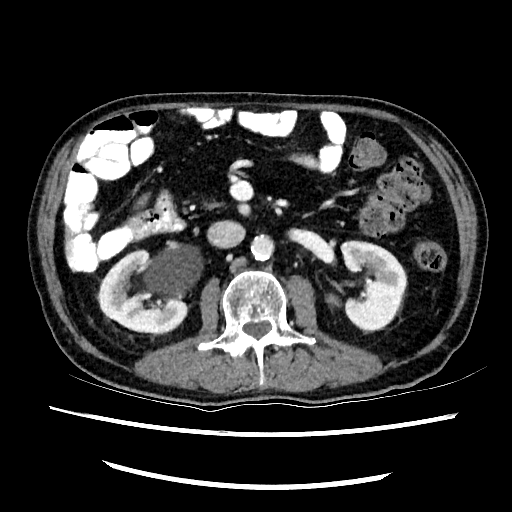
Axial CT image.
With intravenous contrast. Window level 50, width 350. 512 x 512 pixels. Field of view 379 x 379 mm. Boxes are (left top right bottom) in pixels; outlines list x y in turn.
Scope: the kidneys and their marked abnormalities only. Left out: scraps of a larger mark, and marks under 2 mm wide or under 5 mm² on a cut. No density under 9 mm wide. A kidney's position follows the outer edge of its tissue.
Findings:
Right kidney tissue: outline (138 250 145 250 149 254 149 261 147 262 147 265 142 266 139 268 138 267 128 277 126 285 124 286 124 289 126 290 127 295 129 297 140 296 139 299 142 303 142 307 147 309 148 311 149 309 162 309 169 301 173 300 181 301 182 303 184 303 186 307 186 315 184 320 173 330 162 332 161 334 132 331 129 328 122 326 115 320 109 319 100 307 100 286 103 283 103 280 109 272 109 270 120 259); the slice crosses its mid portion. Left kidney tissue: outline (349 240 358 240 367 243 372 243 389 251 403 266 404 271 406 273 407 285 405 286 404 295 403 299 401 300 399 311 396 313 393 319 380 330 362 330 361 328 355 326 351 322 349 317 346 315 346 312 344 311 344 304 347 300 353 299 359 301 360 303 362 303 367 298 365 292 366 281 374 279 374 275 372 271 367 269 365 266 361 266 358 271 353 272 344 262 342 250 340 247 342 246 342 243); the slice crosses its mid portion.
No focal abnormality is marked in either kidney on this image.